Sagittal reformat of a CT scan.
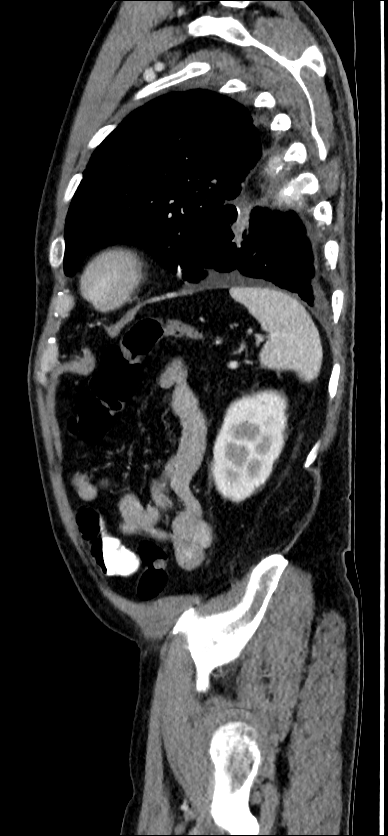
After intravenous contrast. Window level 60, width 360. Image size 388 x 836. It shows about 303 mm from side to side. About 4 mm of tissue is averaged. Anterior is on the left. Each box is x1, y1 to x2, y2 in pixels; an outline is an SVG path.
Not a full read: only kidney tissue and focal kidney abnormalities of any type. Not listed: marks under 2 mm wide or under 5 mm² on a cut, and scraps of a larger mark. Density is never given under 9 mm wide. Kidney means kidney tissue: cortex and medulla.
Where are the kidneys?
Left kidney x1=210 y1=389 x2=289 y2=504.
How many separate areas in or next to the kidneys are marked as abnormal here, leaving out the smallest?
None to list on this cut.